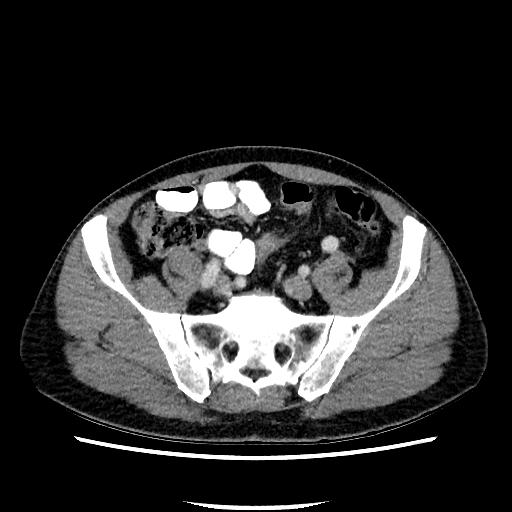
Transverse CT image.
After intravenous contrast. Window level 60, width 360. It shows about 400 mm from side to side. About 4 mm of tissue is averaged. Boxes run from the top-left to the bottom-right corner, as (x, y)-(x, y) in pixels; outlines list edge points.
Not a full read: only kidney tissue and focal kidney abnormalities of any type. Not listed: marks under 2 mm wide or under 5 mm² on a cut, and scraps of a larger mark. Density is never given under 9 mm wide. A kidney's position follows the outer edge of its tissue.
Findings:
This slice is roughly 10 cm below the level of the kidneys and shows no kidney.